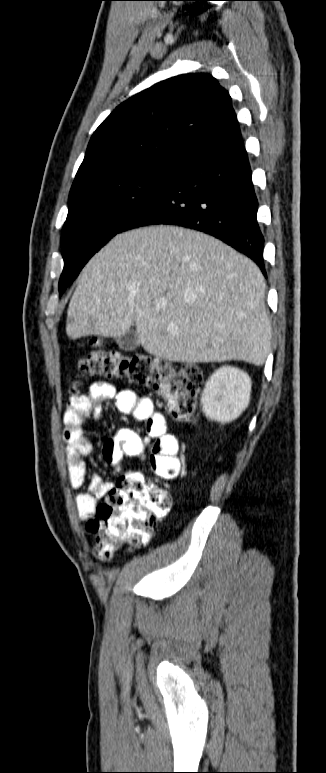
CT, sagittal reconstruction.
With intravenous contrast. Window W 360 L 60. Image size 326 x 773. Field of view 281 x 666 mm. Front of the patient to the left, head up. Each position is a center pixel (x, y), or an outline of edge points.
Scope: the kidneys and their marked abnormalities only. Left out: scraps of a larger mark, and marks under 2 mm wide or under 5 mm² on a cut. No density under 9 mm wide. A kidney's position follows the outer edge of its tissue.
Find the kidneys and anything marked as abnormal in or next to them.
Right kidney tissue: outline (225, 367) (244, 371) (250, 378) (251, 388) (248, 407) (233, 420) (221, 423) (217, 420) (212, 420) (207, 416) (202, 406) (202, 395) (209, 378) (216, 371).
No focal abnormality is marked in the right kidney on this image.